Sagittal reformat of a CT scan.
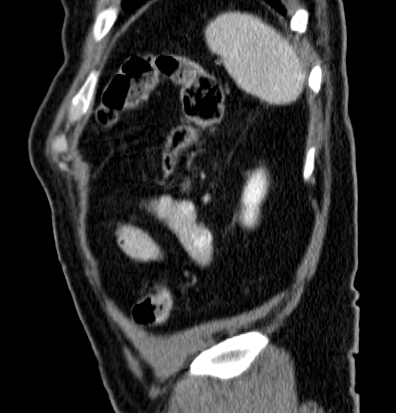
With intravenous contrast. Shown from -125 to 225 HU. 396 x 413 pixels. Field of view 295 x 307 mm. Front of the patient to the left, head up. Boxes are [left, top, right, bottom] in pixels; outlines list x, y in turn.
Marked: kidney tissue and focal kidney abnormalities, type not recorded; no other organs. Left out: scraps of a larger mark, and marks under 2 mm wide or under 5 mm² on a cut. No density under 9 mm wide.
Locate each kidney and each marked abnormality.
The left renal parenchyma is at [240, 171, 270, 226].
The left kidney shows no marked abnormality here.